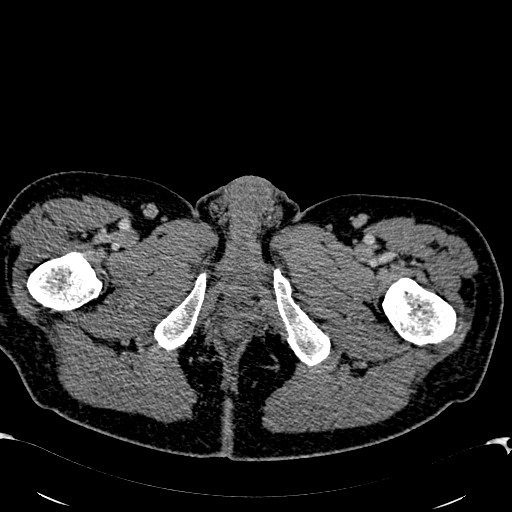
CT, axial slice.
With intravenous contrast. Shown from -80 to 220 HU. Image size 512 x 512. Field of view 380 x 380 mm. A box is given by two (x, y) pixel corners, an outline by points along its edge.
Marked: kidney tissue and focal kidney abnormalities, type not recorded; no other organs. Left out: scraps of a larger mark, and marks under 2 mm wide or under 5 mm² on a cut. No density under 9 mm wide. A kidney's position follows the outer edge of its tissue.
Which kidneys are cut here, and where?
No kidney is on this slice, which lies about 16 cm below the level of the kidneys.
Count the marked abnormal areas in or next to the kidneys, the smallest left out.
None.